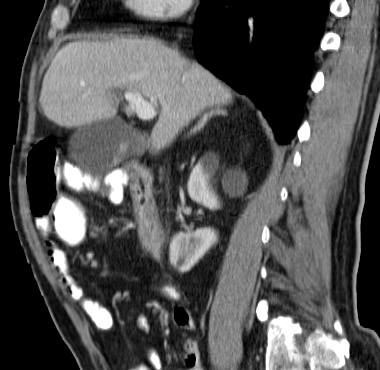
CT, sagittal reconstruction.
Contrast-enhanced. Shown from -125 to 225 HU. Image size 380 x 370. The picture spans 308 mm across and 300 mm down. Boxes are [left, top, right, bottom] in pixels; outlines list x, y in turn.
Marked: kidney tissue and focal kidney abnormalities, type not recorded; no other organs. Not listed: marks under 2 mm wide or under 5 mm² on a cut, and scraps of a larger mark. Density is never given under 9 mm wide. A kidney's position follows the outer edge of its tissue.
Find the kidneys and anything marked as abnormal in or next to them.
Right kidney tissue: in two parts, outline [207, 227, 214, 228, 218, 236, 216, 242, 208, 249, 204, 257, 201, 258, 195, 265, 187, 270, 178, 269, 184, 263, 184, 259, 182, 257, 181, 257, 177, 262, 177, 268, 171, 265, 170, 250, 171, 242, 174, 238, 180, 234, 190, 235, 197, 228] and outline [200, 161, 207, 171, 210, 172, 215, 171, 213, 189, 220, 202, 218, 208, 206, 208, 201, 205, 198, 205, 197, 202, 193, 198, 190, 197, 188, 189, 190, 176, 193, 169].
| Finding | Site and notes | Size | Density | Location |
|---|---|---|---|---|
| focal lesion, right kidney | lower third | 9 mm | - | [175, 256, 186, 268] |
| focal lesion, right kidney | upper third | 17 mm | mean about 10 HU, close to water in density | [200, 151, 219, 174] |
| focal lesion, right kidney | posterior upper third; on this cut it lies apart from the kidney tissue, which it reaches on other slices | 29 mm | attenuation near 10 HU, close to water in density | [221, 166, 249, 199] |